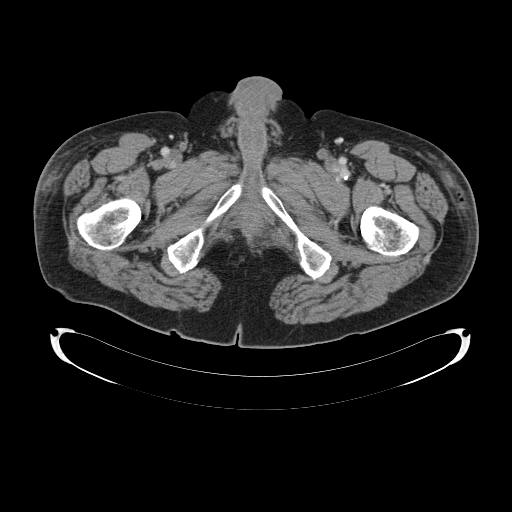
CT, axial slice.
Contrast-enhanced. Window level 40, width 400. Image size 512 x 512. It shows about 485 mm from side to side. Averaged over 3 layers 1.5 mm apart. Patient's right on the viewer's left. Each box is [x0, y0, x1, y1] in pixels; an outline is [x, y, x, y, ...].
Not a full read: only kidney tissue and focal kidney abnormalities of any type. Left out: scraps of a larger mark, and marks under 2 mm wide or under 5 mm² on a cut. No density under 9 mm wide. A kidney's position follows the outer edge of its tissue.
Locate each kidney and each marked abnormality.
No kidney is on this slice, which lies about 21 cm below the level of the kidneys.